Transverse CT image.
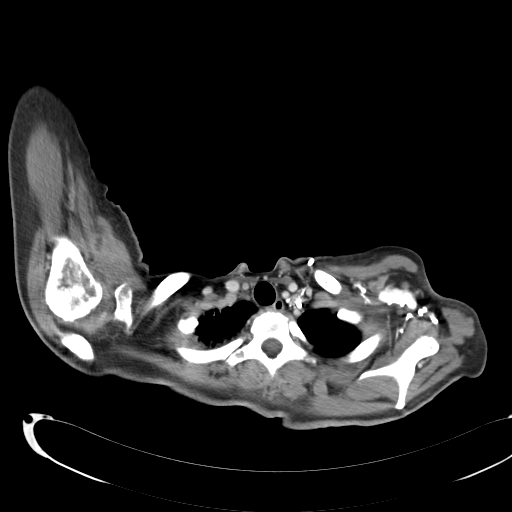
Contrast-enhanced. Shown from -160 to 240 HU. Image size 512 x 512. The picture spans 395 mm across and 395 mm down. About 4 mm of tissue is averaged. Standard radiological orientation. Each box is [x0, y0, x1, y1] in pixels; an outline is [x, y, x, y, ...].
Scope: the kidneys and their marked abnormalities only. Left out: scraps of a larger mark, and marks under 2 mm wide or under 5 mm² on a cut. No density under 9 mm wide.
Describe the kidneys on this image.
The slice lies above the level of the kidneys, by roughly 21 cm; no kidney tissue is cut.